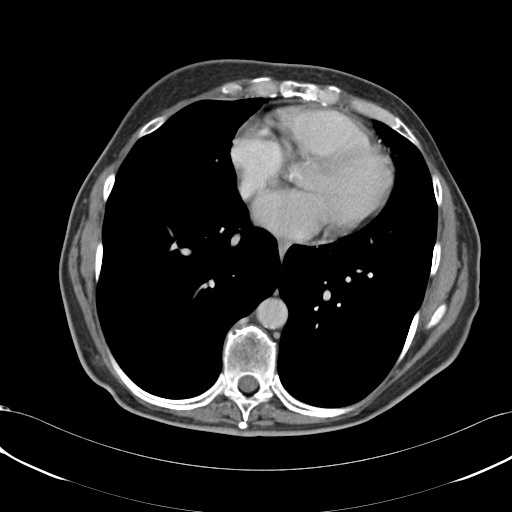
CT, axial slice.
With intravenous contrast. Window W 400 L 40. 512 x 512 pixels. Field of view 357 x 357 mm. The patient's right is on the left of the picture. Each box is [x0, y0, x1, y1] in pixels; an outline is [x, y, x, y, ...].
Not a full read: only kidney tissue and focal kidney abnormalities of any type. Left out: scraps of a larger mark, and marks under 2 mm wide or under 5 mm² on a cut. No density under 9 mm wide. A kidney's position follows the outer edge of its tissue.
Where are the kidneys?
This slice is about 12 cm above the level of the kidneys and shows no kidney.
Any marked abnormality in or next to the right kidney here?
No.
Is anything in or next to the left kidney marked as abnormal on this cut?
No.